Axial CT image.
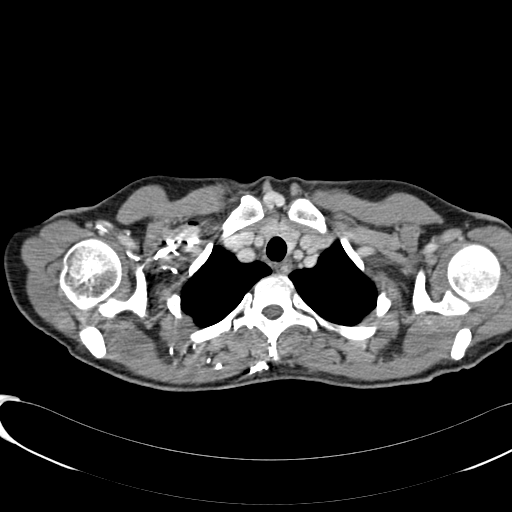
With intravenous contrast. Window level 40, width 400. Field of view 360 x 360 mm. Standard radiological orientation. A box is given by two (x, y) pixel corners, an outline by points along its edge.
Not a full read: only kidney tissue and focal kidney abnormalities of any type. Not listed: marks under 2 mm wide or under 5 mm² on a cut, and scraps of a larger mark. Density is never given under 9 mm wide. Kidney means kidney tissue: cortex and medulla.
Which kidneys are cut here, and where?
This slice is roughly 23 cm above the level of the kidneys and shows no kidney.
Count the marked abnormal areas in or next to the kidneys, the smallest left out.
None.